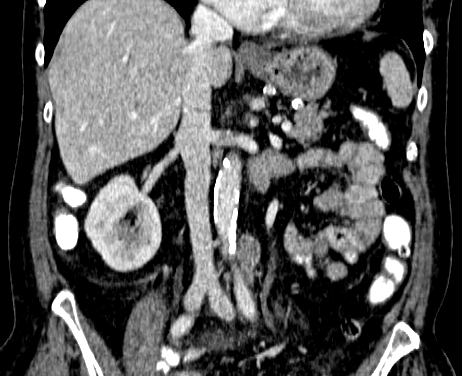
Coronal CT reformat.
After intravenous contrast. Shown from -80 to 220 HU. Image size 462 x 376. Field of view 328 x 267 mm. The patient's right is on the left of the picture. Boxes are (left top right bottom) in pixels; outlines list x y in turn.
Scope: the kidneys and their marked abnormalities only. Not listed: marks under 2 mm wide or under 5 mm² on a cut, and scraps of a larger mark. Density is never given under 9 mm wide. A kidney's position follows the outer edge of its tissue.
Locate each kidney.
Right kidney tissue: outline (122 177 131 179 137 185 137 188 141 192 149 196 156 207 162 228 159 248 143 266 130 272 118 272 110 266 106 262 102 254 95 247 92 239 85 232 85 224 88 213 91 210 104 186 108 186). The left kidney is not seen on this cut.
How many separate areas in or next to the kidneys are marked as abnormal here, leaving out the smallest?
None.
The right kidney shows no marked lesion here.